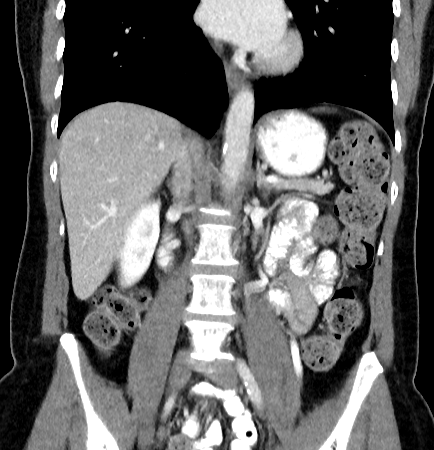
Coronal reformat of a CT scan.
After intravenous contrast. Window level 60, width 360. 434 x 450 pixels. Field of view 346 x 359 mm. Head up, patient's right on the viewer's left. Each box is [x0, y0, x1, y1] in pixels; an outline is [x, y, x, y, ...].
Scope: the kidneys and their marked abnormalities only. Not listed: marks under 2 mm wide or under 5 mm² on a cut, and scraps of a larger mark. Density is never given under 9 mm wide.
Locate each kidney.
The right renal parenchyma is at [117, 201, 162, 286]. The left kidney is not seen on this cut.
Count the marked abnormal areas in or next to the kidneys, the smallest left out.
None.
No focal abnormality is marked in the right kidney on this image.